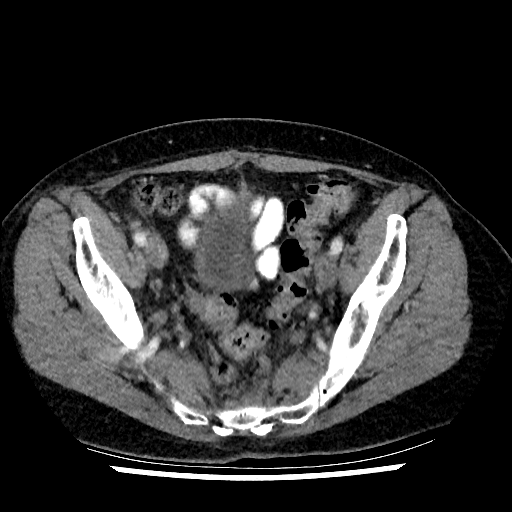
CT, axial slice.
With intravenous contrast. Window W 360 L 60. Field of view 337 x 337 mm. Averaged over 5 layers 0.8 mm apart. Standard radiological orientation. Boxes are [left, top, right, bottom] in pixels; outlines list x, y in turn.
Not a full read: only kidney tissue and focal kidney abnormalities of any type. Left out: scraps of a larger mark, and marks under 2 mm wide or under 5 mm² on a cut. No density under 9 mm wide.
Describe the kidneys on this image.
No kidney is on this slice, which lies roughly 12 cm below the level of the kidneys.